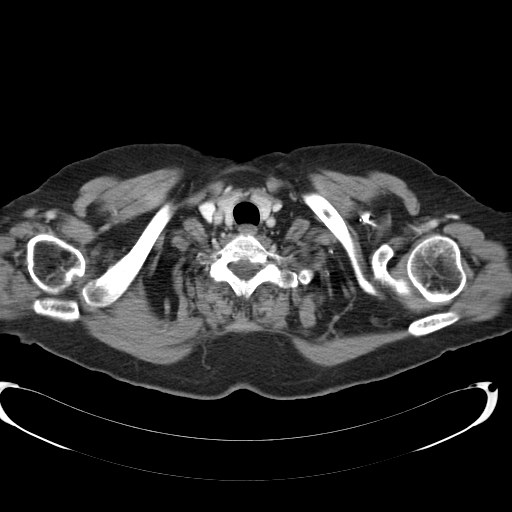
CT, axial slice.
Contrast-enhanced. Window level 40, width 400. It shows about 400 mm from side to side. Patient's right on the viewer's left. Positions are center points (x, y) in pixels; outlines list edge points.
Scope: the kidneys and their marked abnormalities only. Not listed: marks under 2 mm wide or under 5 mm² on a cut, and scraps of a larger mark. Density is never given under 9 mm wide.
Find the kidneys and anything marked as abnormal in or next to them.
No kidney is on this slice, which lies about 30 cm above the level of the kidneys.